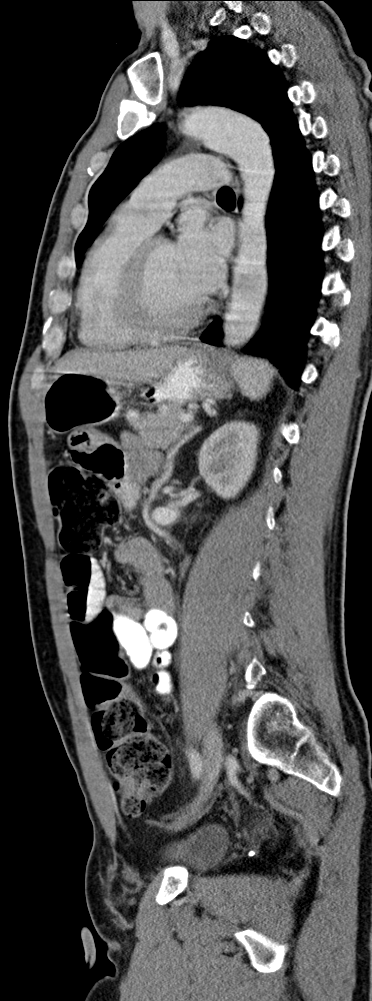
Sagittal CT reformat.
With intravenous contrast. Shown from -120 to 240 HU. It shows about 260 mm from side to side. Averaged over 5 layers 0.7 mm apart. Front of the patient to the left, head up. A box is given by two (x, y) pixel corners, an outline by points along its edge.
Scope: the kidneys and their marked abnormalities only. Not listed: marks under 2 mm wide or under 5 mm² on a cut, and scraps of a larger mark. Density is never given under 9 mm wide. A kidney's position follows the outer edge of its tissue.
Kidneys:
Left kidney tissue: outline (233, 420) (248, 421) (255, 424) (259, 428) (259, 444) (255, 467) (247, 486) (238, 497) (226, 500) (219, 497) (213, 490) (208, 487) (200, 476) (198, 468) (198, 458) (200, 449) (206, 439) (217, 428) (226, 422).
The left kidney shows no marked abnormality here.